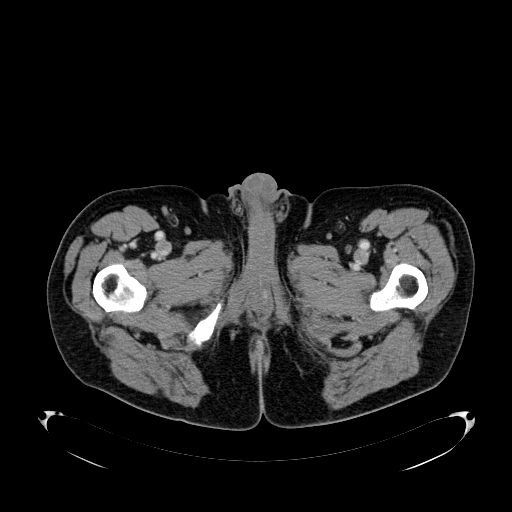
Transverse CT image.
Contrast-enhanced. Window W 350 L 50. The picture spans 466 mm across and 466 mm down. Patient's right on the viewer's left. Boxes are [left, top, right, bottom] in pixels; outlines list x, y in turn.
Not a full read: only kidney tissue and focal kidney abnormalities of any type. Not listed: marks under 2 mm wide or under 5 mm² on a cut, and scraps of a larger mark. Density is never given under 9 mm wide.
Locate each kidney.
No kidney is on this slice, which lies about 28 cm below the level of the kidneys.
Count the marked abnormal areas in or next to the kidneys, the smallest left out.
None.